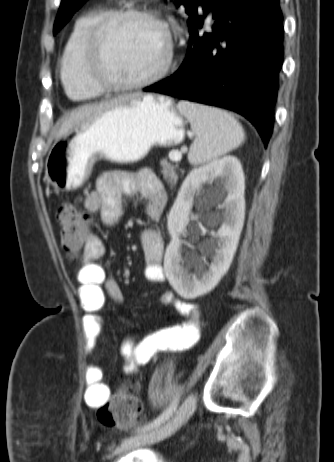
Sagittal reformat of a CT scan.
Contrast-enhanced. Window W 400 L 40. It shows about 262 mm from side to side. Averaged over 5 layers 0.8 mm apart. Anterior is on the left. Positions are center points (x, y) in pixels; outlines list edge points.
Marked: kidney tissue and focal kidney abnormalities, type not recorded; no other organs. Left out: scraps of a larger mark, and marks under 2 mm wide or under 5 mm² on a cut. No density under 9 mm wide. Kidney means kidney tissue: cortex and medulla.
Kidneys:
Left kidney tissue: outline (223, 155) (235, 155) (239, 159) (242, 169) (244, 171) (244, 225) (242, 227) (239, 244) (233, 257) (231, 266) (227, 273) (223, 276) (217, 286) (209, 293) (193, 301) (188, 301) (176, 293) (164, 273) (163, 259) (168, 244) (171, 240) (171, 236) (167, 229) (167, 217) (182, 183) (190, 171) (194, 168) (212, 162).
No focal abnormality is marked in the left kidney on this image.